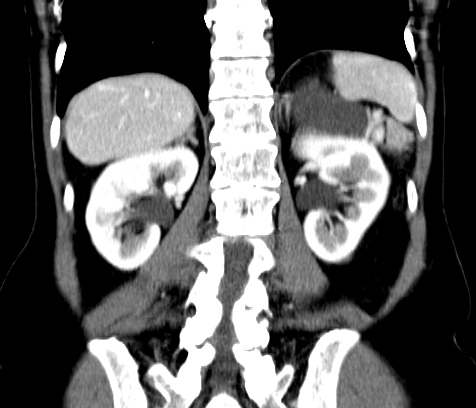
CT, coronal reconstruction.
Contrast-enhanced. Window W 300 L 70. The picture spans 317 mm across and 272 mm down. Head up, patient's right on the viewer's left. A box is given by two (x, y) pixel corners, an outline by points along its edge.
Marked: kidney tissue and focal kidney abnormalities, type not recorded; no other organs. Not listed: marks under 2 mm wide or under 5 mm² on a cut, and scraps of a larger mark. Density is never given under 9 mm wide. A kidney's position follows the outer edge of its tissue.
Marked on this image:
Right kidney tissue: outline (177, 147) (188, 149) (196, 156) (198, 160) (199, 167) (194, 182) (191, 184) (189, 191) (174, 193) (164, 189) (164, 182) (168, 178) (166, 176) (159, 176) (156, 179) (158, 186) (157, 189) (147, 194) (137, 196) (130, 202) (126, 207) (128, 210) (128, 215) (124, 225) (125, 237) (128, 238) (131, 236) (136, 236) (143, 229) (152, 223) (159, 226) (160, 228) (160, 239) (147, 263) (139, 268) (134, 268) (131, 270) (123, 270) (118, 268) (107, 259) (105, 259) (93, 243) (89, 230) (85, 223) (85, 212) (92, 192) (104, 170) (111, 163) (125, 158) (159, 153). Left kidney tissue: outline (308, 133) (317, 135) (344, 135) (353, 138) (358, 138) (366, 144) (373, 147) (377, 151) (389, 176) (388, 192) (382, 208) (361, 237) (360, 241) (351, 255) (340, 263) (328, 263) (320, 259) (314, 253) (307, 241) (304, 231) (304, 224) (310, 211) (323, 212) (324, 221) (329, 226) (331, 226) (334, 223) (338, 222) (345, 211) (346, 202) (350, 199) (350, 188) (345, 187) (343, 185) (334, 185) (323, 179) (317, 162) (314, 159) (304, 157) (296, 149) (298, 138).
No lesion is recorded in either kidney on this cut.